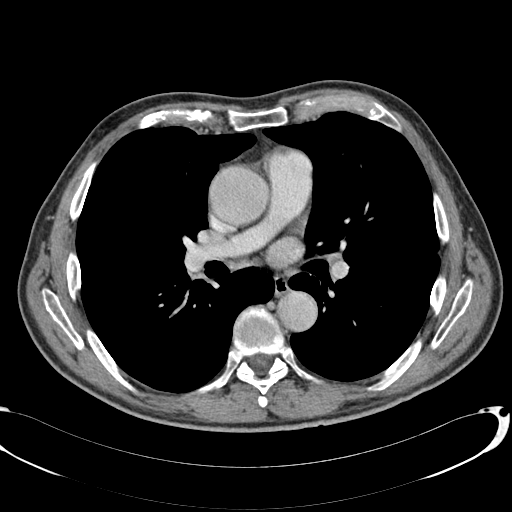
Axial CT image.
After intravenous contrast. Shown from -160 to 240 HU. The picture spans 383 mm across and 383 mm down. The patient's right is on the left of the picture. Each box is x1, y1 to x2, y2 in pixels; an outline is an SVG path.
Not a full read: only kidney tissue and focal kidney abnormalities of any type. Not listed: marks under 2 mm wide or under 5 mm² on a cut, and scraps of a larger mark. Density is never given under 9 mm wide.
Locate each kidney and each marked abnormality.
This slice is about 15 cm above the level of the kidneys and shows no kidney.